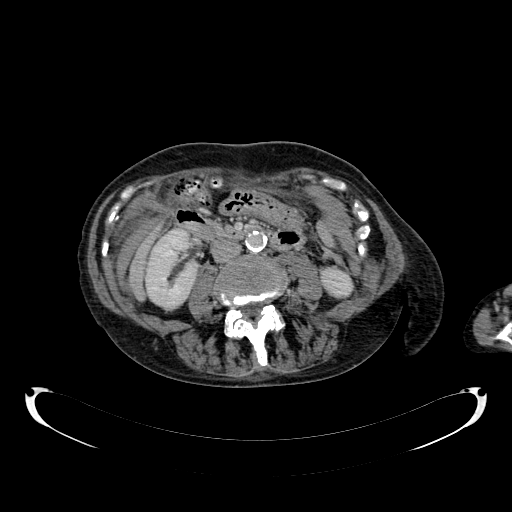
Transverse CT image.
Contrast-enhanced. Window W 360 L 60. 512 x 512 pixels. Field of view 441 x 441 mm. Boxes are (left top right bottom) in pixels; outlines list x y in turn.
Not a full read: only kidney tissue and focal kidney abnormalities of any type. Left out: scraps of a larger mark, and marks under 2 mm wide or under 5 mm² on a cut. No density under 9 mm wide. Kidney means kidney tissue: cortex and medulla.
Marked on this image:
Right kidney tissue: (143 227 200 312). Left kidney (318 265 356 301), cut through its lower third.
No focal abnormality is marked in either kidney on this image.